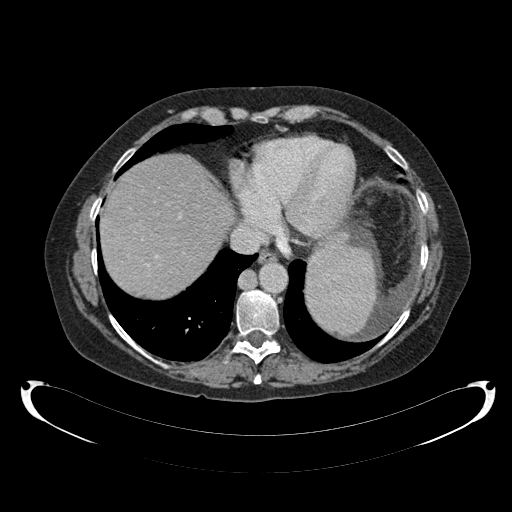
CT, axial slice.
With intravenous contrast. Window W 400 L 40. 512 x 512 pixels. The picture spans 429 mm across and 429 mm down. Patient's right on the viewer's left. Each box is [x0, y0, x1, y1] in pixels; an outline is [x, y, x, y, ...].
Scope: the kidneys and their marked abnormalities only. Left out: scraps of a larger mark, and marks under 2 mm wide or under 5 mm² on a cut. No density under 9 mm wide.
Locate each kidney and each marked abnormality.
The slice lies above the level of the kidney, by about 6 cm; no kidney tissue is cut.